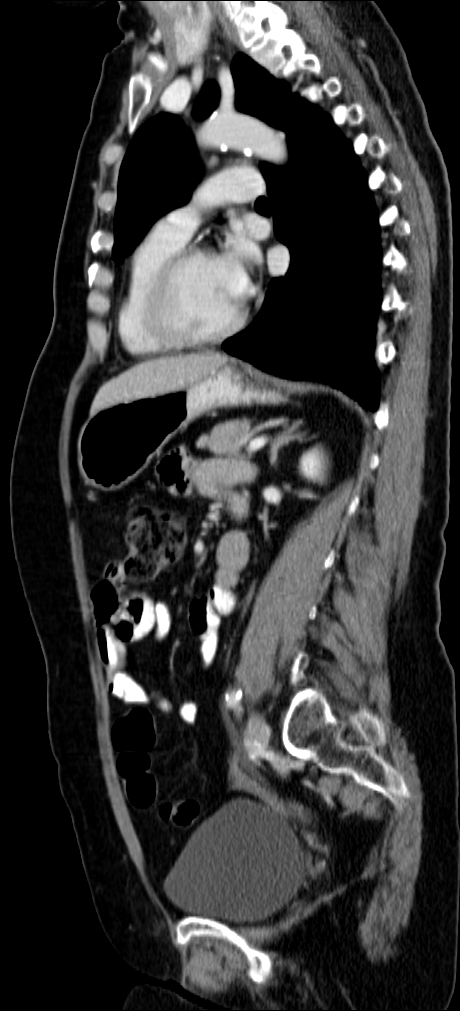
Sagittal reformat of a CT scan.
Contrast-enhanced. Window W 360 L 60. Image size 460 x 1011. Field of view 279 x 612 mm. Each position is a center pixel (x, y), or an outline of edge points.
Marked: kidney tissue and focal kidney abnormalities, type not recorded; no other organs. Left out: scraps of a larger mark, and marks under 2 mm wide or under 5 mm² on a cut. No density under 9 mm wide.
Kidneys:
Left kidney tissue: outline (316, 448) (322, 453) (325, 458) (325, 477) (321, 482) (312, 482) (305, 478) (302, 472) (303, 454).
No focal abnormality is recorded in the left kidney on this cut.